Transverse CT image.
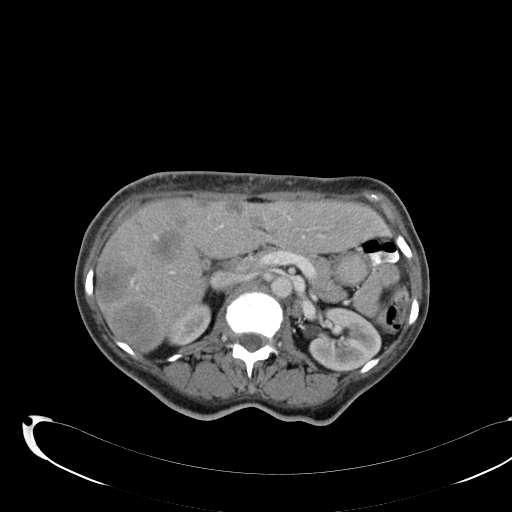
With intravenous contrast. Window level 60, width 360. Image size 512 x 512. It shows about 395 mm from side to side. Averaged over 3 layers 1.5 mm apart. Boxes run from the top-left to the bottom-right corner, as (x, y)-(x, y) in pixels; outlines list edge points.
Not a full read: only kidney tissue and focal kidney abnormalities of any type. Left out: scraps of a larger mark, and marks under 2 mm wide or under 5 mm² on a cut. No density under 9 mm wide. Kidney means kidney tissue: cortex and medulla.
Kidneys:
Right kidney (167, 303)-(212, 347); the slice crosses its upper pole. Left kidney tissue: (308, 305)-(382, 372), at the level of its interpolar region.
No focal abnormality is marked in either kidney on this image.